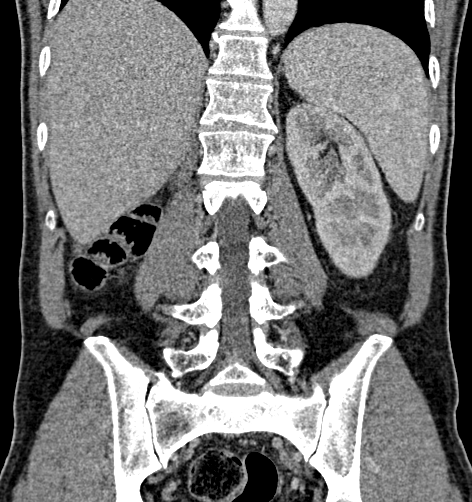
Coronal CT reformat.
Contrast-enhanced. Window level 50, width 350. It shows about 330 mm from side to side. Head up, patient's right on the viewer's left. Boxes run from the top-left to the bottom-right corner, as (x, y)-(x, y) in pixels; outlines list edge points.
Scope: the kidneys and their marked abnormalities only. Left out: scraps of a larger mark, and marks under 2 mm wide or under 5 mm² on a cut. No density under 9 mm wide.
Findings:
The right kidney is not seen on this cut. The left renal parenchyma is at (283, 101)-(393, 280).
The left kidney shows no marked lesion here.